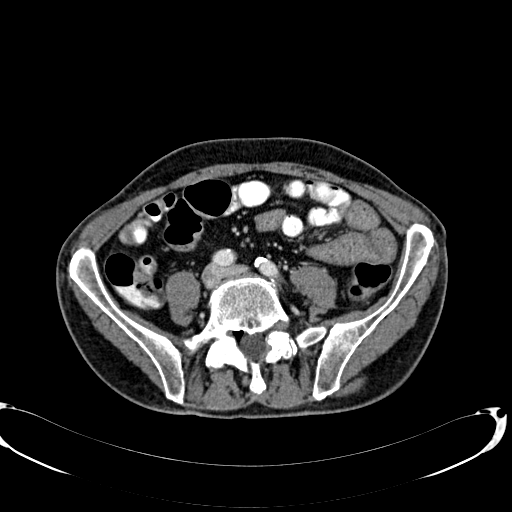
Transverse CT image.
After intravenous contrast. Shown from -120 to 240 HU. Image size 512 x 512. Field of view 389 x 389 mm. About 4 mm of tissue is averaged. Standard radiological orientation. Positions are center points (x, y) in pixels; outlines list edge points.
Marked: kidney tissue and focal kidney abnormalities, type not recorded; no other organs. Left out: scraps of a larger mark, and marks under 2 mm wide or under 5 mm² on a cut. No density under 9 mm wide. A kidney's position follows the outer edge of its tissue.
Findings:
The slice lies below the level of the kidney, by roughly 5 cm; no kidney tissue is cut.